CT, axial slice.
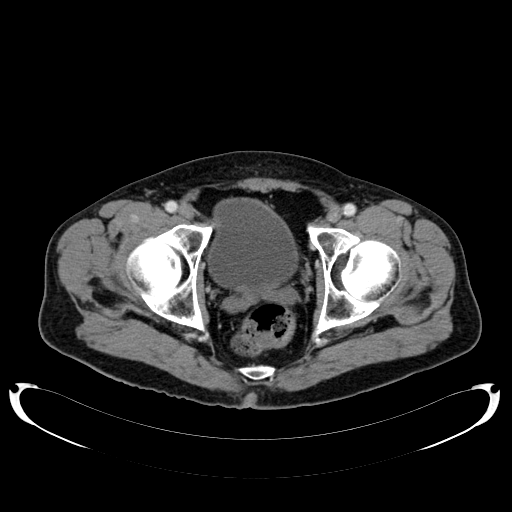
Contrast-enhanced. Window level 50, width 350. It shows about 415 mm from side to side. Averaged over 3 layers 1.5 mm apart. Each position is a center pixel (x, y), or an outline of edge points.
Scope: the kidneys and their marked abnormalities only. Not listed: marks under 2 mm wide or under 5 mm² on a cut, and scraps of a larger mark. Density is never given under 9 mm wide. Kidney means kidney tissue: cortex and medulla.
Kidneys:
No kidney is on this slice, which lies roughly 17 cm below the level of the kidneys.